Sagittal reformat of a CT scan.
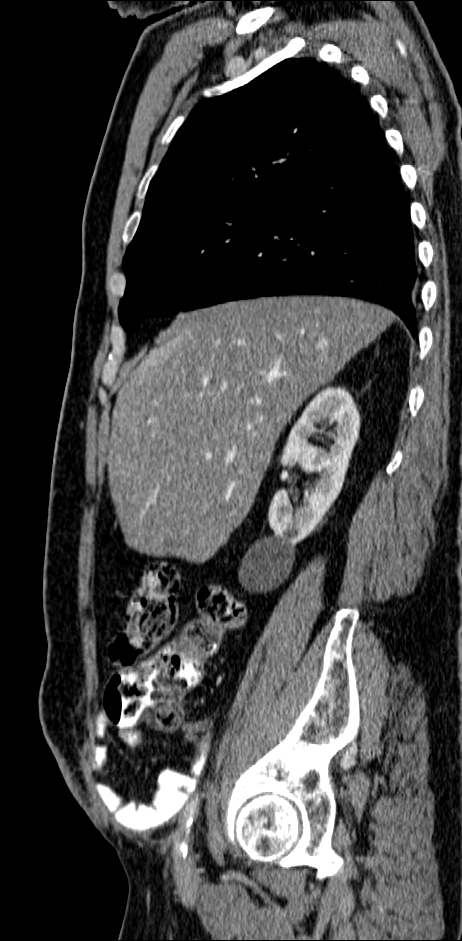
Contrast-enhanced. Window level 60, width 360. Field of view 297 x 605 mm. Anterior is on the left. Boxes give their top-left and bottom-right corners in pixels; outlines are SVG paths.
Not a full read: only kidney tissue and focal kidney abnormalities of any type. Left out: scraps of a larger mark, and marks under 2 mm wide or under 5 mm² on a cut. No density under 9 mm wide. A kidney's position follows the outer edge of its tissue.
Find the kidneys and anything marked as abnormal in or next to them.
Right kidney tissue: outline M334 385H341L346 390L357 409L361 424L359 428V438L353 448L349 464L345 473L342 488L335 501L328 508L321 521L312 532L301 541L293 544L292 540L297 538L298 531L300 529L294 523H293L283 532L282 537H277L269 521V509L272 500L275 498L278 490H284L289 496L288 499L291 507L293 509H299L304 505V500L309 498L317 479L327 470L325 469H319L315 472H310L306 469H303L301 465H284L281 461L289 444L288 437L295 425L298 423L305 409L320 392Z.
The right kidney has a lesion of 53 mm, anterior lower third, outline M292 523H295L300 530L298 532L297 539H294L292 541V545L294 547L295 553L290 574L288 577L277 588L267 593H251L246 590L239 579V572L242 561L248 551L255 545L256 542L260 539H264L269 535L281 537L283 535V531Z; about 10 HU inside, darker than the nearby kidney tissue (about 125 HU).